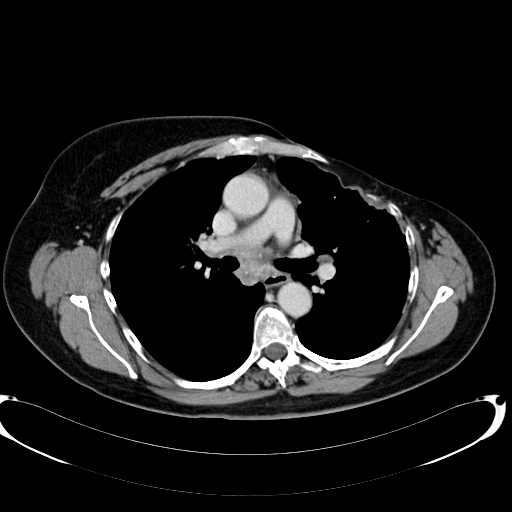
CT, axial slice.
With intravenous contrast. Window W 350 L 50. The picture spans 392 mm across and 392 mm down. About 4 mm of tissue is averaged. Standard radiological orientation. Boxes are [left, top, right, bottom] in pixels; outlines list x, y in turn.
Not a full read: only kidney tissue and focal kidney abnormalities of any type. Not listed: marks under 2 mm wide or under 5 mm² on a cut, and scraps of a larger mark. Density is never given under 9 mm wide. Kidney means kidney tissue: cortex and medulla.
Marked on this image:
The slice lies above the level of the kidneys, by roughly 16 cm; no kidney tissue is cut.